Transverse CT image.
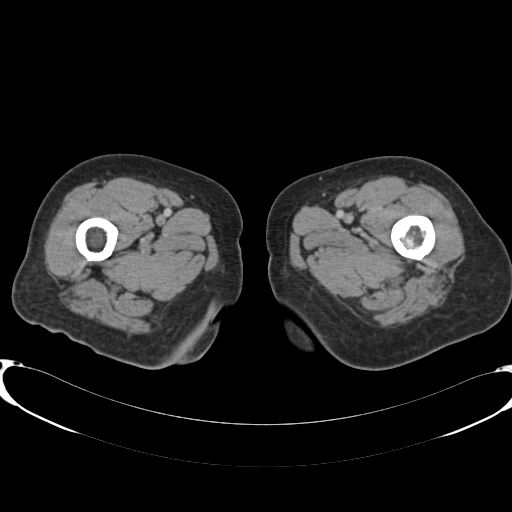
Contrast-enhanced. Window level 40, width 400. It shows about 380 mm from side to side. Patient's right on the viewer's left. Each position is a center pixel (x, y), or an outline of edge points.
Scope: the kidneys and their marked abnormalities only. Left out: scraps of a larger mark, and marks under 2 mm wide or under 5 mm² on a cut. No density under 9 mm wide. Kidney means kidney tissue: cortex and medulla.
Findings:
No kidney is on this slice, which lies roughly 25 cm below the level of the kidneys.